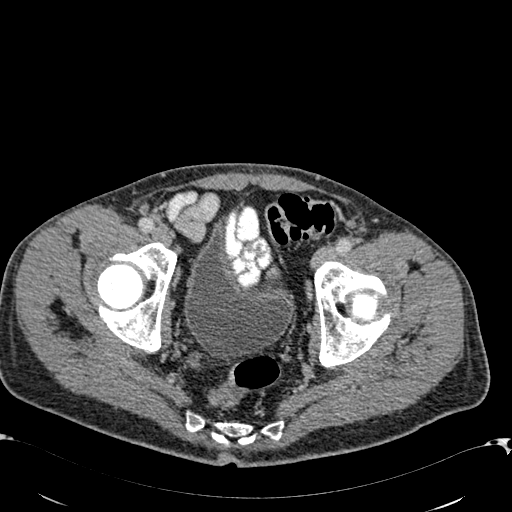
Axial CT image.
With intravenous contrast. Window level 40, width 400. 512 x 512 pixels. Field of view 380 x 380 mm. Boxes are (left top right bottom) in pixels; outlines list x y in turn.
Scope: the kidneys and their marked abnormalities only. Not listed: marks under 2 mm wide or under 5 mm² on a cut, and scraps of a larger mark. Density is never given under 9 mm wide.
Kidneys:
This slice is about 8 cm below the level of the kidneys and shows no kidney.